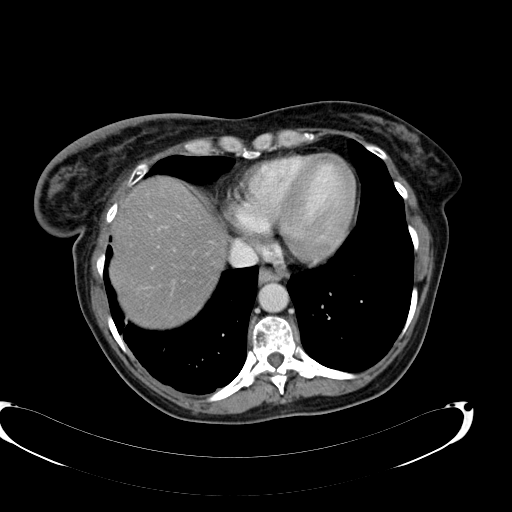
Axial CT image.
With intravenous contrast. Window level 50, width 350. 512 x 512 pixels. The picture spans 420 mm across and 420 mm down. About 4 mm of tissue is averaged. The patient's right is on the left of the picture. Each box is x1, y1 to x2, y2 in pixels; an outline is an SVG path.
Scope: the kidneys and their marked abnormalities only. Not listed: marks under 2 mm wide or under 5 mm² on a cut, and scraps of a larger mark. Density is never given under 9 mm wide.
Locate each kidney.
This slice is about 6 cm above the level of the kidneys and shows no kidney.
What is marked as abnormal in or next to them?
None.